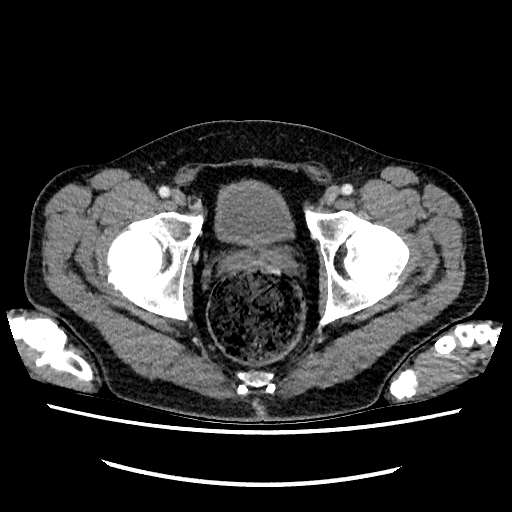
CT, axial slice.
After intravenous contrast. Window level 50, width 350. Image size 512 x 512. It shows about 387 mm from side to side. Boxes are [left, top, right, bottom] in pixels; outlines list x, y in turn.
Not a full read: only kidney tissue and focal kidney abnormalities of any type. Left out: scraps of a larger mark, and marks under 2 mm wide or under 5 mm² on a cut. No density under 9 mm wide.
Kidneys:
The slice lies below the level of the kidney, by roughly 18 cm; no kidney tissue is cut.